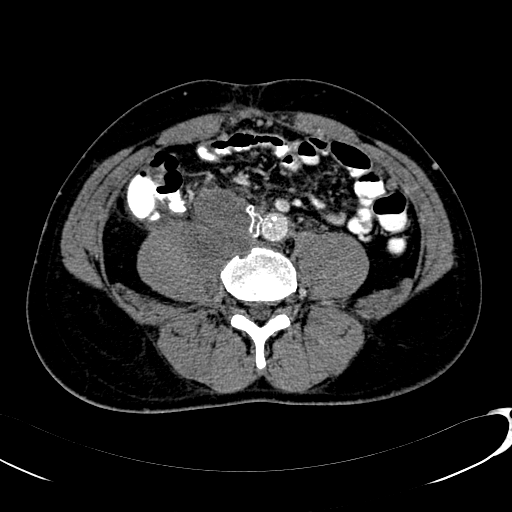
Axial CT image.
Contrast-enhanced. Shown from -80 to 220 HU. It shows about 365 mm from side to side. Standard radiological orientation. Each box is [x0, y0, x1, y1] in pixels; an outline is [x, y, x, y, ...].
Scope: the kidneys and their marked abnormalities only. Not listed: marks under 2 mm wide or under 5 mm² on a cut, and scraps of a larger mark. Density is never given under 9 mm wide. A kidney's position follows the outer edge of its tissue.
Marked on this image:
The slice lies below the level of the kidneys, by roughly 3 cm; no kidney tissue is cut.